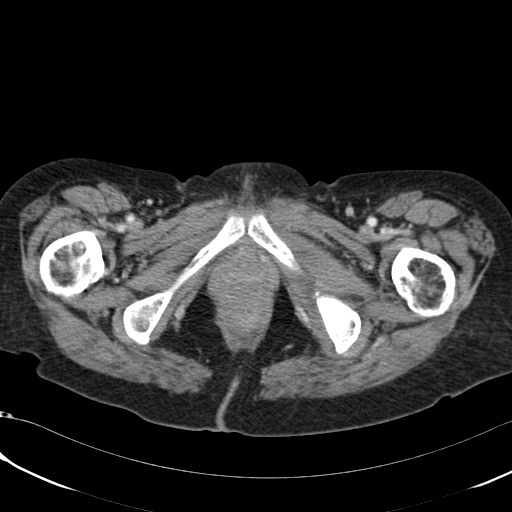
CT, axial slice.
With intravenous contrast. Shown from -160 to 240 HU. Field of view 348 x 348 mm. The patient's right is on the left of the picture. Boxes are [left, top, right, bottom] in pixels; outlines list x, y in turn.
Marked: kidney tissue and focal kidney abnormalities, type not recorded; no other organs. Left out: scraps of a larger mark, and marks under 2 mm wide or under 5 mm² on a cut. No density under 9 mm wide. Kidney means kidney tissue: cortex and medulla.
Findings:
The slice lies below the level of the kidneys, by roughly 20 cm; no kidney tissue is cut.